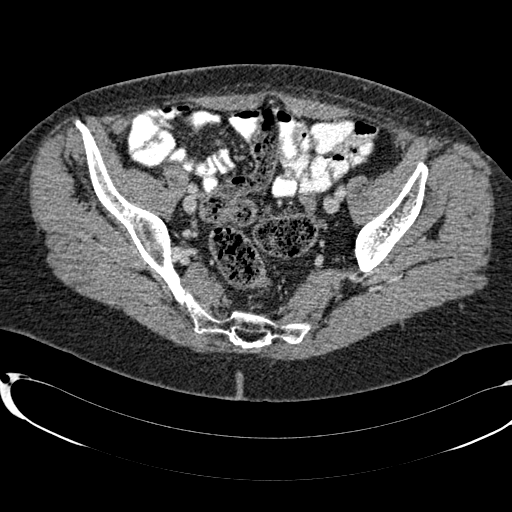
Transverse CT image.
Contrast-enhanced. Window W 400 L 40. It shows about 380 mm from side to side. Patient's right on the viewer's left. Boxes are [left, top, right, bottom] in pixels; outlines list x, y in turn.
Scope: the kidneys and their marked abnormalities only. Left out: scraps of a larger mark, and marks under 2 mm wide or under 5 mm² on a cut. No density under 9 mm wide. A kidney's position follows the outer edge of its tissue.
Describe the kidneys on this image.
The slice lies below the level of the kidneys, by about 7 cm; no kidney tissue is cut.